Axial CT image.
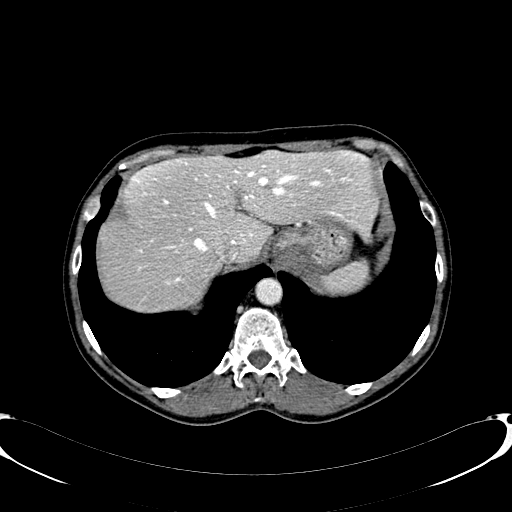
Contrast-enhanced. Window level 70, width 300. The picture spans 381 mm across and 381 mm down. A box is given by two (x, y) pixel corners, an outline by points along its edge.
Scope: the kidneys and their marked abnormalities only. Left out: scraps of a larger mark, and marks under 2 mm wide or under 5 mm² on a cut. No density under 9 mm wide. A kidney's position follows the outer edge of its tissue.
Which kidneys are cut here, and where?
No kidney is on this slice, which lies less than 3 cm above the level of the kidneys.
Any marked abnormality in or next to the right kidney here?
No.
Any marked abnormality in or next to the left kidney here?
No.